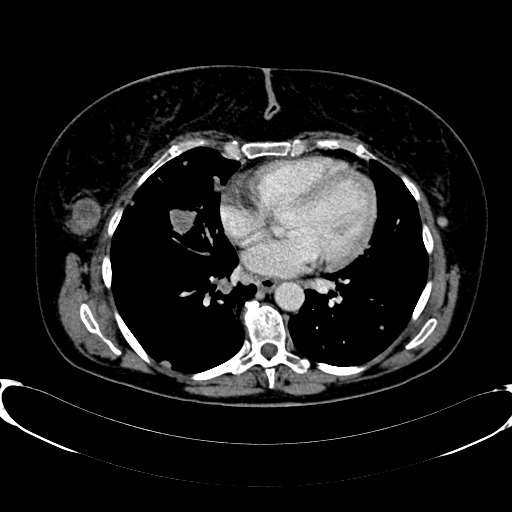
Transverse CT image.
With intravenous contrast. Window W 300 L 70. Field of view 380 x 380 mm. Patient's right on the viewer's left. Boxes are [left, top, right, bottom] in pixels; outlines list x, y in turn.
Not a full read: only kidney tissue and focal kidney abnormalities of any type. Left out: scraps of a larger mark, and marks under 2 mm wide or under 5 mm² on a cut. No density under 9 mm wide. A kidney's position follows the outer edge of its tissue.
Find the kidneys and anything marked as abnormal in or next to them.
The slice lies above the level of the kidneys, by about 8 cm; no kidney tissue is cut.